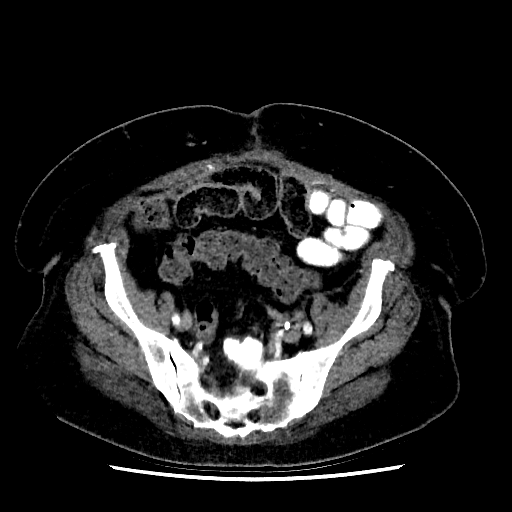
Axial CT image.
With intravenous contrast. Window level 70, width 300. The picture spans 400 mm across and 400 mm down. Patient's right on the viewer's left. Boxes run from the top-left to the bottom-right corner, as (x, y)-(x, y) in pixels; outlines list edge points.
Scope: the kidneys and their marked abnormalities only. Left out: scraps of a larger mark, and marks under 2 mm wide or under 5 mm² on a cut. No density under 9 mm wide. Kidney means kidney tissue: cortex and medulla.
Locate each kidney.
The slice lies below the level of the kidneys, by about 7 cm; no kidney tissue is cut.
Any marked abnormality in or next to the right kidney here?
No.
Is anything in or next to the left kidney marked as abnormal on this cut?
No.